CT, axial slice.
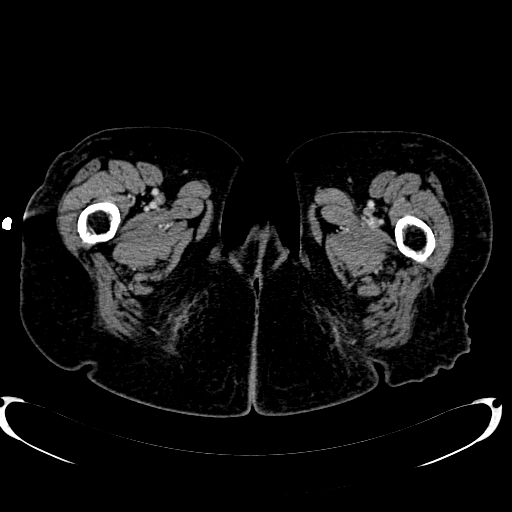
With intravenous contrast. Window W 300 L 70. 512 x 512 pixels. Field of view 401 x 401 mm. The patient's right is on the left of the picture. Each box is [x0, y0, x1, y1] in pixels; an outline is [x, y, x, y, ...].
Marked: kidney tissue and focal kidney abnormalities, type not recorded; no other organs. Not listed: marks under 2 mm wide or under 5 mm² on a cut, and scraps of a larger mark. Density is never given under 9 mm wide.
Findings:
No kidney is on this slice, which lies about 22 cm below the level of the kidneys.